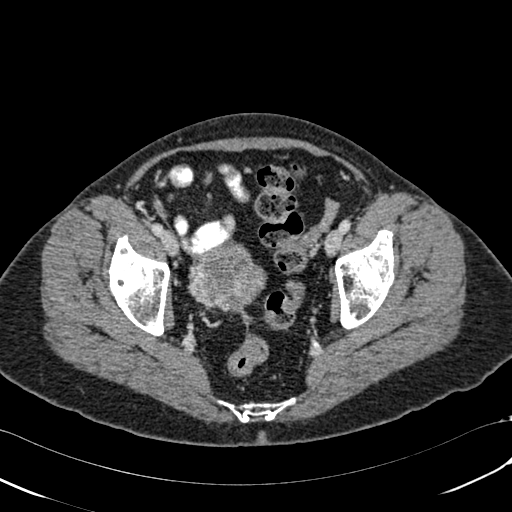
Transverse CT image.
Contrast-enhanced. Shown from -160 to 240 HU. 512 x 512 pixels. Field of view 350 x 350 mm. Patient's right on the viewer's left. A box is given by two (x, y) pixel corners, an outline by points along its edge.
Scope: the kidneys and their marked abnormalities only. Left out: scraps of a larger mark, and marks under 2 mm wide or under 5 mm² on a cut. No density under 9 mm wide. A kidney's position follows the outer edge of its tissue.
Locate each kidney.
This slice is roughly 12 cm below the level of the kidneys and shows no kidney.
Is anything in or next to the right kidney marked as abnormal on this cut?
No.
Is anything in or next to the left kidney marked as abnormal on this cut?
No.